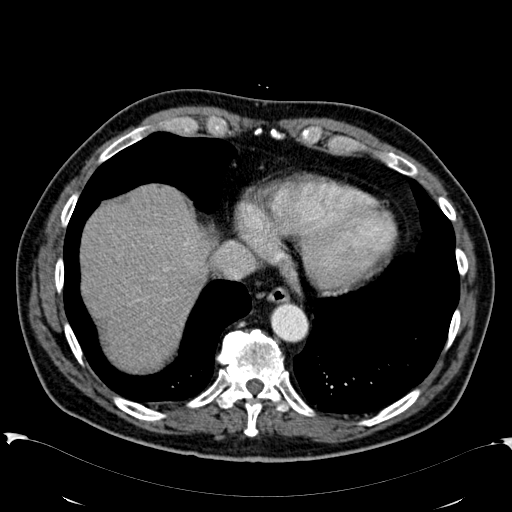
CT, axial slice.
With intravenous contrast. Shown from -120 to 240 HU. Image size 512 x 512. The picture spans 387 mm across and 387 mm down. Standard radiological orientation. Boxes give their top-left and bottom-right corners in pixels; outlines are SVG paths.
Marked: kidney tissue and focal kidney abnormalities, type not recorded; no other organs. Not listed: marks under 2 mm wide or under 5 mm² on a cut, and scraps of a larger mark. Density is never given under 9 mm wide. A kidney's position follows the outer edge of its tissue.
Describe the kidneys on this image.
This slice is roughly 4 cm above the level of the kidneys and shows no kidney.